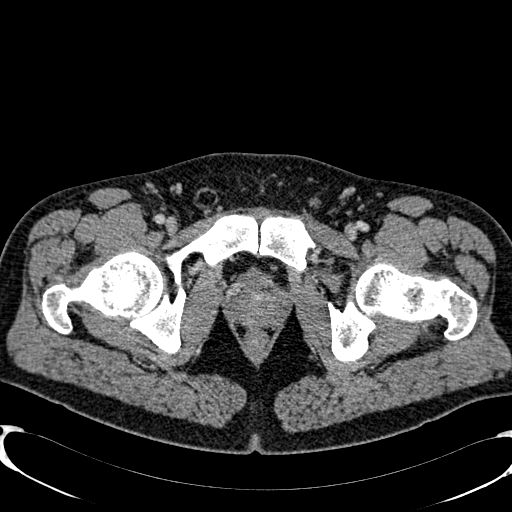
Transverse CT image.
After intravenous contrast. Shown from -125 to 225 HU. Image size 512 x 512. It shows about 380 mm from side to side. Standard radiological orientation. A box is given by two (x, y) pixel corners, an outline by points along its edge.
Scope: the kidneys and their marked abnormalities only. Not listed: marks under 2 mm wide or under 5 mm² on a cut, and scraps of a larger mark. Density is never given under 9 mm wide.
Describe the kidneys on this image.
This slice is roughly 24 cm below the level of the kidneys and shows no kidney.